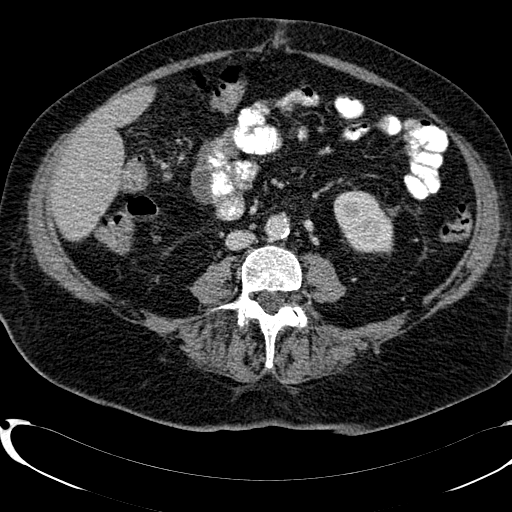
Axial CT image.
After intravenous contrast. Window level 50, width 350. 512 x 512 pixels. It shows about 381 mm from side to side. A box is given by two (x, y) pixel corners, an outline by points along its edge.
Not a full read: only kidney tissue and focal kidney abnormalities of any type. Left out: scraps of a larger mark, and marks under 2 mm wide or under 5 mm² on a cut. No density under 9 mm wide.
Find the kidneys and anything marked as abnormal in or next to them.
The right kidney is not seen on this cut. Left kidney tissue: outline (349, 191) (366, 192) (367, 194) (374, 196) (376, 201) (379, 203) (380, 207) (386, 212) (388, 217) (392, 220) (392, 223) (394, 224) (394, 249) (391, 253) (360, 253) (359, 251) (356, 251) (349, 245) (347, 239) (344, 237) (343, 232) (341, 231) (339, 224) (337, 223) (335, 211) (333, 210) (333, 204) (335, 203) (337, 196).
No focal abnormality is marked in the left kidney on this image.